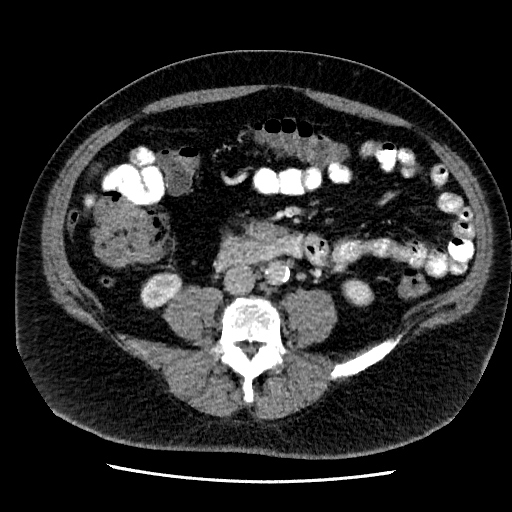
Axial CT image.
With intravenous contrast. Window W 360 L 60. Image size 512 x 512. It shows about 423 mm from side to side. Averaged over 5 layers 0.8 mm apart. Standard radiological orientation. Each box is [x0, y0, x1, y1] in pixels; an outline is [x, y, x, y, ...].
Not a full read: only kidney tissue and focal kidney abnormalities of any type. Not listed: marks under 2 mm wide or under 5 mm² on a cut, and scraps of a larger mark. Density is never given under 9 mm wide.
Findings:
Right kidney [138, 271, 183, 310]; the slice crosses its lower pole. The left renal parenchyma is at [342, 278, 376, 308], cut through its lower pole.
No focal lesion is recorded in either kidney on this cut.